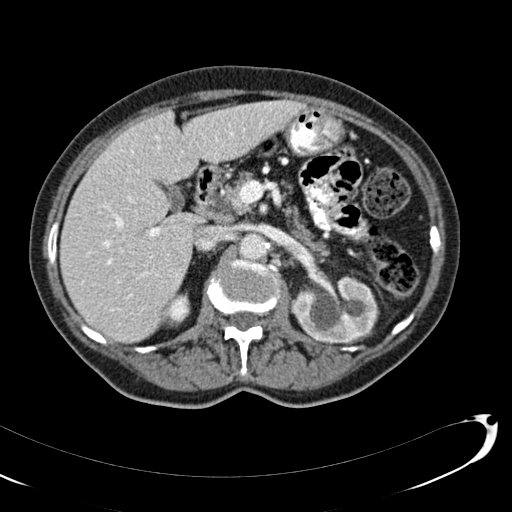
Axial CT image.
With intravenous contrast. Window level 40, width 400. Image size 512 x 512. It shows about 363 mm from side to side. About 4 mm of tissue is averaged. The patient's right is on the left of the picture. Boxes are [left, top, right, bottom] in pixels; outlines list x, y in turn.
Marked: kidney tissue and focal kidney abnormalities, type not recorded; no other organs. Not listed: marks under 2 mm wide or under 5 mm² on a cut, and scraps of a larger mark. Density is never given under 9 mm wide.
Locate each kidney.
Right kidney tissue: outline [185, 293, 188, 295, 189, 300, 189, 315, 181, 323, 177, 323, 175, 321, 174, 321, 172, 324, 166, 323, 165, 322, 166, 309, 168, 308, 169, 305, 171, 304, 172, 300, 176, 296, 184, 295]; the slice crosses its upper pole. Left kidney tissue: outline [346, 276, 349, 278, 357, 279, 359, 282, 368, 286, 371, 289, 378, 306, 377, 322, 372, 328, 370, 334, 354, 341, 353, 343, 323, 343, 322, 341, 317, 341, 310, 337, 300, 326, 298, 318, 293, 313, 293, 303, 298, 298, 300, 292, 312, 292, 316, 296, 312, 312, 315, 316, 315, 319, 321, 324, 330, 324, 335, 322, 344, 312, 352, 315, 358, 315, 361, 310, 360, 305, 356, 302, 347, 302, 341, 296, 339, 291, 339, 281, 341, 278, 345, 278].
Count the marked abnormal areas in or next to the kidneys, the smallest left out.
None to list on this cut.
The left kidney shows no marked abnormality here.